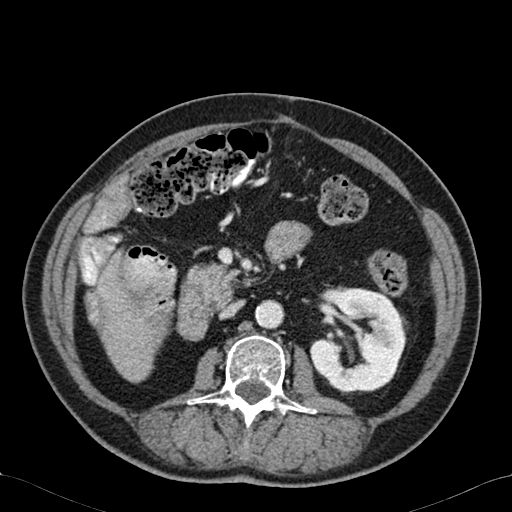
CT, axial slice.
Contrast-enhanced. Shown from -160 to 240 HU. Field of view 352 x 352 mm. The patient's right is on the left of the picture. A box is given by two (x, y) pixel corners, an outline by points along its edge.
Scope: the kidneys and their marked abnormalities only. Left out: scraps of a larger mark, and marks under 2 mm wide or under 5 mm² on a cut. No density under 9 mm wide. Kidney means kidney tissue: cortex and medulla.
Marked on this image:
There is no right kidney. Left kidney tissue: outline (347, 288) (366, 289) (385, 296) (400, 312) (406, 325) (407, 334) (405, 338) (405, 345) (399, 359) (397, 370) (392, 378) (382, 387) (374, 391) (344, 391) (335, 388) (315, 369) (313, 366) (313, 360) (311, 359) (311, 348) (314, 342) (320, 339) (325, 339) (339, 347) (339, 357) (341, 364) (344, 368) (353, 368) (365, 363) (364, 360) (359, 354) (359, 336) (360, 333) (370, 328) (370, 324) (367, 319) (364, 316) (350, 318) (347, 317) (343, 314) (336, 303) (329, 302) (325, 299) (325, 294) (327, 292) (336, 292), at the level of its mid portion.
| Finding and side | Description | Size on this cut | Attenuation | Position |
|---|---|---|---|---|
| abnormality, left kidney | seen only at its margin on this cut | - | - | (402, 317)-(410, 333) |